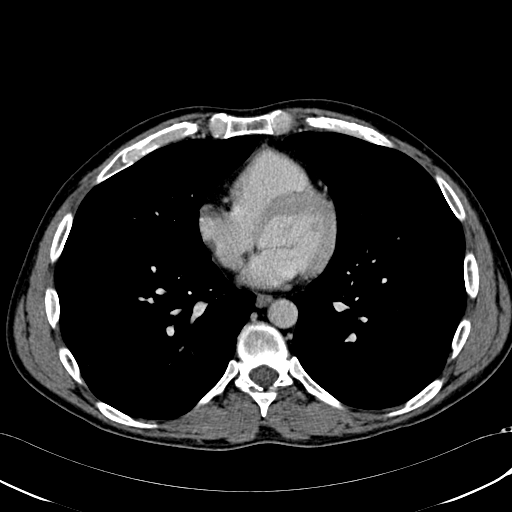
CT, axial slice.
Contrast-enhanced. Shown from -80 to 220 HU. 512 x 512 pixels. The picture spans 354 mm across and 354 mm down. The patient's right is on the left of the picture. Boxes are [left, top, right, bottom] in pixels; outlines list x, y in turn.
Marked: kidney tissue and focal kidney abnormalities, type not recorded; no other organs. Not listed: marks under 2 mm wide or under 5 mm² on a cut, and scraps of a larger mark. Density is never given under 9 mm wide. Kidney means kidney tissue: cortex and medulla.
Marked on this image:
No kidney is on this slice, which lies about 11 cm above the level of the kidneys.